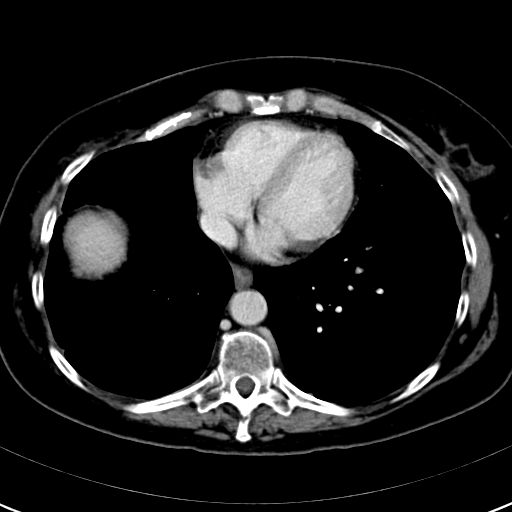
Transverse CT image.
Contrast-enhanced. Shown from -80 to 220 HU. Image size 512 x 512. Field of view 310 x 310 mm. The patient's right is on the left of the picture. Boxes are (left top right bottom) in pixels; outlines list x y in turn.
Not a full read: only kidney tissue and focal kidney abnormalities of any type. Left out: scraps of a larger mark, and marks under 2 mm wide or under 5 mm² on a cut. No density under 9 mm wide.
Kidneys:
The slice lies above the level of the kidneys, by about 7 cm; no kidney tissue is cut.